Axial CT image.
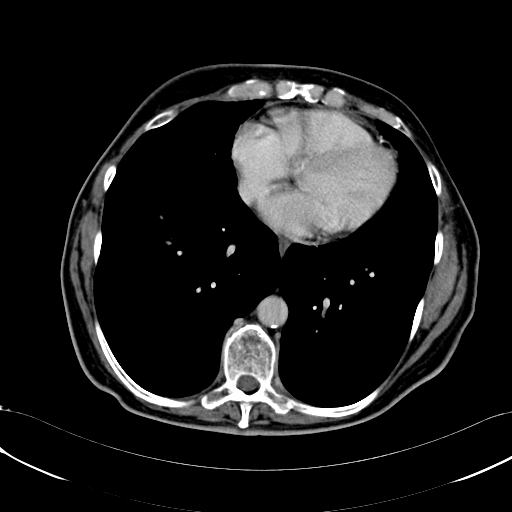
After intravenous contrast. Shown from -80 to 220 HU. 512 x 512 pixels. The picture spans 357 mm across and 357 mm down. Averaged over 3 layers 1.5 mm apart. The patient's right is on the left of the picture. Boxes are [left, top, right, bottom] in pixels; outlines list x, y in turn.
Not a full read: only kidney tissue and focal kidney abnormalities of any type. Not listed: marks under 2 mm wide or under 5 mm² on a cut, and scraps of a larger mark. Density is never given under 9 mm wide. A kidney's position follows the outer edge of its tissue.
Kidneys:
This slice is roughly 11 cm above the level of the kidneys and shows no kidney.